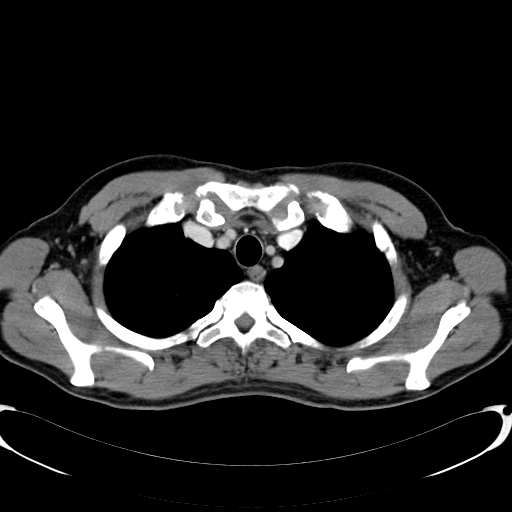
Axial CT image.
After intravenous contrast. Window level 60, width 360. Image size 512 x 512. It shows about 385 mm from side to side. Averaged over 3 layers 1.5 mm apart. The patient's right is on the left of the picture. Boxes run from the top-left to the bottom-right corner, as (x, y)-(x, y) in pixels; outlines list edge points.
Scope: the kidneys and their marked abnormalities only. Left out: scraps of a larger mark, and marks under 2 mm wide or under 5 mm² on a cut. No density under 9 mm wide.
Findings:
No kidney is on this slice, which lies about 28 cm above the level of the kidneys.